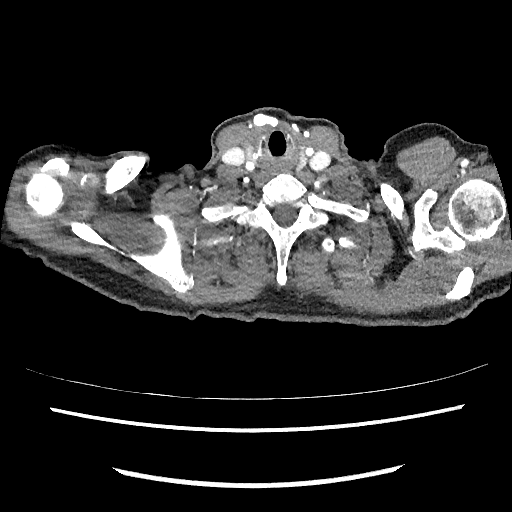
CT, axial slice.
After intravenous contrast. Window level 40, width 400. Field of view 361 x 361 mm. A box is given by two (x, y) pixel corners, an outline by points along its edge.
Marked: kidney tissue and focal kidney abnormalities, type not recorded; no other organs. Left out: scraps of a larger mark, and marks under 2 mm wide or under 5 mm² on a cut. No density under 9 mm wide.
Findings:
This slice is roughly 23 cm above the level of the kidneys and shows no kidney.